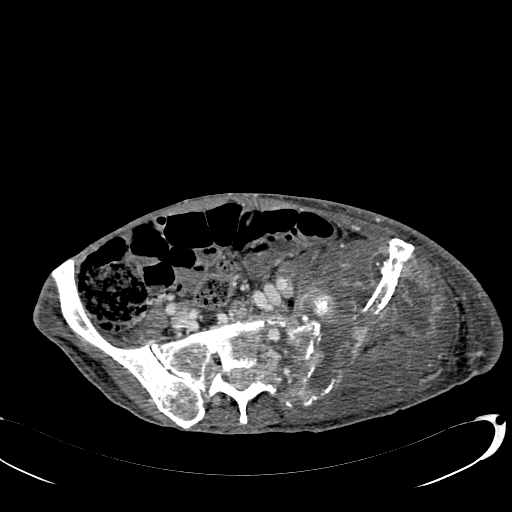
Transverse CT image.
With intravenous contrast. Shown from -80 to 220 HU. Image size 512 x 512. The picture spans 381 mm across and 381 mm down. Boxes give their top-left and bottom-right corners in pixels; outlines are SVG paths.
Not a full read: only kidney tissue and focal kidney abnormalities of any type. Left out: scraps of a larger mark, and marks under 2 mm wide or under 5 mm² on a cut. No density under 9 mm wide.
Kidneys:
The slice lies below the level of the kidney, by about 4 cm; no kidney tissue is cut.